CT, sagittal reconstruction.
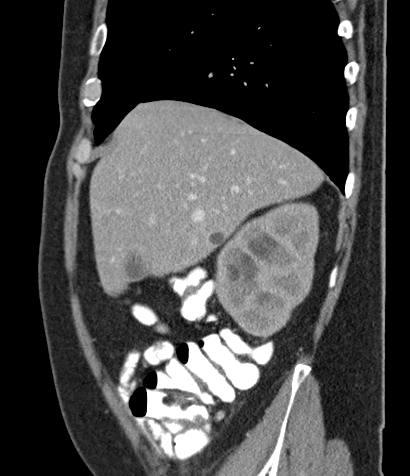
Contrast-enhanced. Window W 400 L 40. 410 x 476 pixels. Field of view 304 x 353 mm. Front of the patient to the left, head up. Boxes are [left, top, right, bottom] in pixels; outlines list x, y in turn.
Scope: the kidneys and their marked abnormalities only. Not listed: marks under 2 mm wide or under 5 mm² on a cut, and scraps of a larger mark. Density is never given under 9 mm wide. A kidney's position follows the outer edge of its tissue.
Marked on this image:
The right renal parenchyma is at [214, 202, 321, 339].